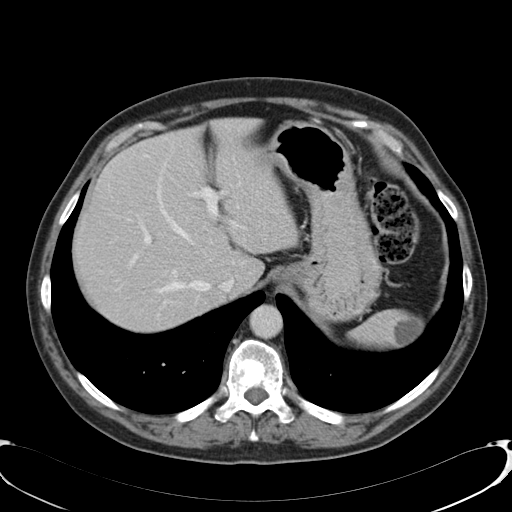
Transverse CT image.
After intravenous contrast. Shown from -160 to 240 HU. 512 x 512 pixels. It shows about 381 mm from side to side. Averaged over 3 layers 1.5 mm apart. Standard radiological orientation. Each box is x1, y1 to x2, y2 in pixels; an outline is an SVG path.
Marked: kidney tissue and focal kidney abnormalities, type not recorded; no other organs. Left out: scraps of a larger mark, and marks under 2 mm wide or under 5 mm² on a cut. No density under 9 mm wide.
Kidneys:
No kidney is on this slice, which lies about 5 cm above the level of the kidneys.